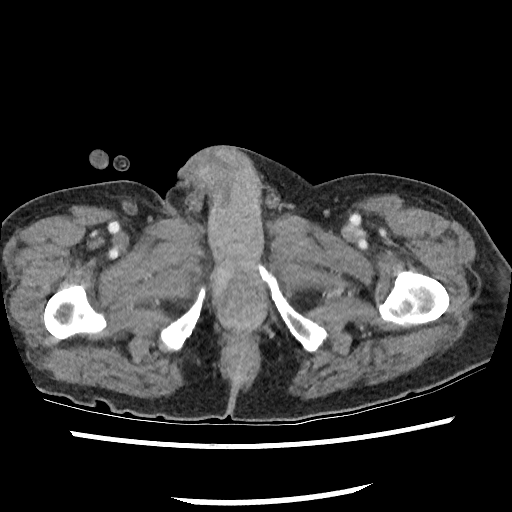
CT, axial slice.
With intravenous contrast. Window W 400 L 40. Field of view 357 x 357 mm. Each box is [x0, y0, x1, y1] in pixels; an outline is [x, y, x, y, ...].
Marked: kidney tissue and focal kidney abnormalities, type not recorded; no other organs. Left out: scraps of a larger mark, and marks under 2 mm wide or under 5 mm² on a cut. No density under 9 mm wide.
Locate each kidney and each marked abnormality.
The slice lies below the level of the kidneys, by roughly 17 cm; no kidney tissue is cut.